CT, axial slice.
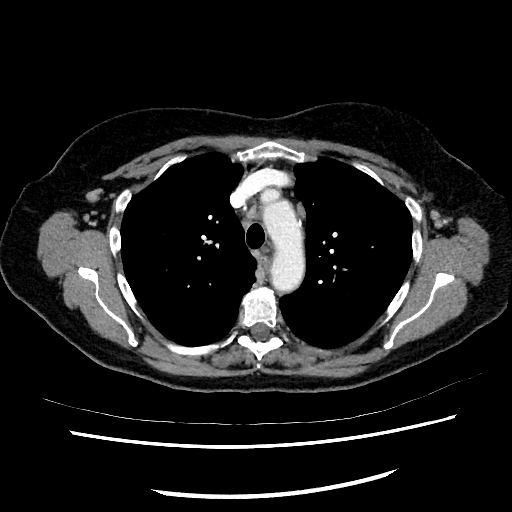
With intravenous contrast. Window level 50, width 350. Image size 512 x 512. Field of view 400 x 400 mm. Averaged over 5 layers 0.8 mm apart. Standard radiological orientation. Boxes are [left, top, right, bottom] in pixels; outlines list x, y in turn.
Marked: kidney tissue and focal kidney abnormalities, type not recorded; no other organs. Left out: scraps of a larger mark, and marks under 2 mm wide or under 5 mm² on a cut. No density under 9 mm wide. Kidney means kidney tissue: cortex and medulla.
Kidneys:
No kidney is on this slice, which lies roughly 17 cm above the level of the kidneys.